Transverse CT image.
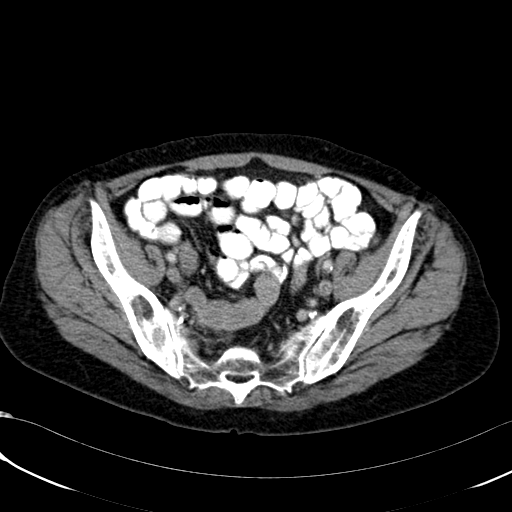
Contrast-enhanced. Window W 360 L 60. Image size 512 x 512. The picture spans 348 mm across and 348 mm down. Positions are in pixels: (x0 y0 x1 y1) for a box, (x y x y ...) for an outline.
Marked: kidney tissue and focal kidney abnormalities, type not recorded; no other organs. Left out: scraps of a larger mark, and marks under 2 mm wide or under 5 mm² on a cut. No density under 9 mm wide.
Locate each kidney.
This slice is roughly 9 cm below the level of the kidneys and shows no kidney.
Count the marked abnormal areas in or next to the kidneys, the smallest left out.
None.